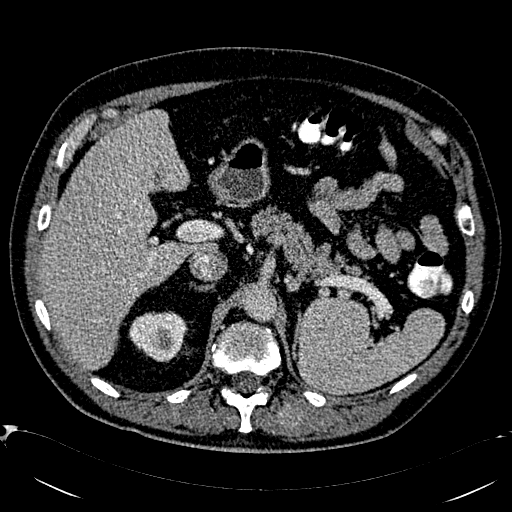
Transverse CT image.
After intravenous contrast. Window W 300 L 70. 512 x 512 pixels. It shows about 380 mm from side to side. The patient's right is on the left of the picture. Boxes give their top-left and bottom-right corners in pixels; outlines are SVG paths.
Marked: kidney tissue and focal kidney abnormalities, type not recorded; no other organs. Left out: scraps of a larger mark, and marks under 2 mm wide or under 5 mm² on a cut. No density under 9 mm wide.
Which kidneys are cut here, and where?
Right kidney tissue: outline M148 313H172L177 314L185 319L186 334L183 338V344L181 349L174 357L169 358L168 360L158 361L148 356L142 349L137 348L135 343L129 337V331L131 330L132 323L136 320V318Z, at the level of its upper pole. No left kidney on this image.
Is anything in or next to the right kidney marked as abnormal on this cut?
No. The right kidney shows no marked abnormality here.
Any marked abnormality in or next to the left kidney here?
No.